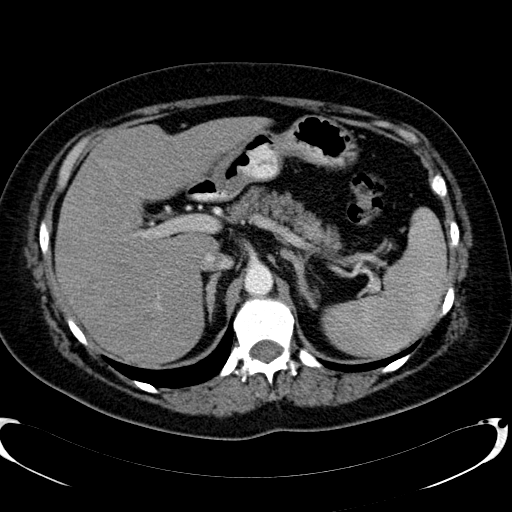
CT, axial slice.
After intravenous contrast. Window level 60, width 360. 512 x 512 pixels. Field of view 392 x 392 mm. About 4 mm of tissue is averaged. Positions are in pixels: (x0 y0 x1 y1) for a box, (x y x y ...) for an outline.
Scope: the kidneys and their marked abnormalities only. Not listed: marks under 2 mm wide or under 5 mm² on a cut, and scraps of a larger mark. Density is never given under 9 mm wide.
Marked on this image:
The slice lies above the level of the kidneys, by less than 3 cm; no kidney tissue is cut.